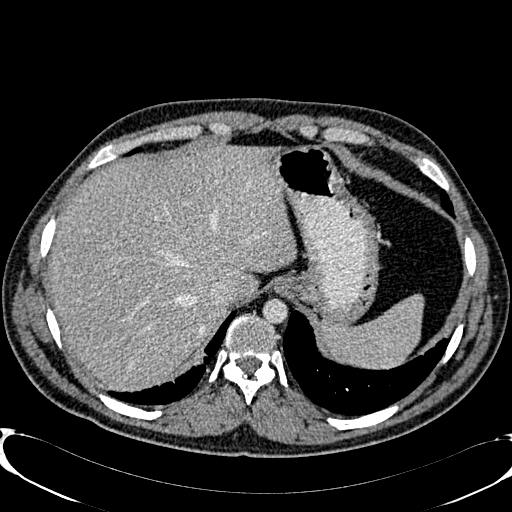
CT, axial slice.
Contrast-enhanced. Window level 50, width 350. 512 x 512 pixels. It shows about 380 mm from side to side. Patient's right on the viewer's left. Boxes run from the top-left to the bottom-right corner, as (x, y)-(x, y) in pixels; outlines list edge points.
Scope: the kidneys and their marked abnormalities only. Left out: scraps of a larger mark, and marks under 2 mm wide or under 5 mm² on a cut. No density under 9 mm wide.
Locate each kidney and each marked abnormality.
The slice lies above the level of the kidneys, by roughly 3 cm; no kidney tissue is cut.